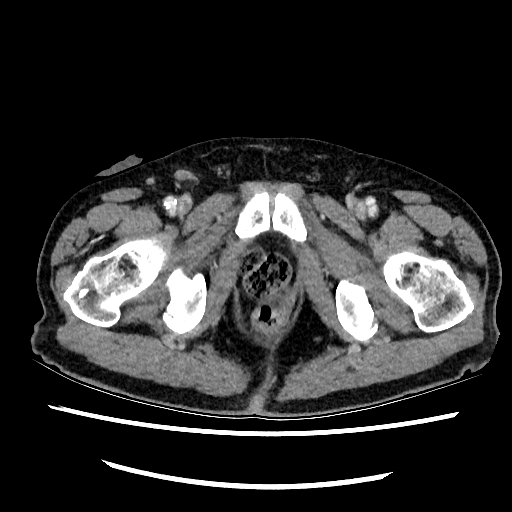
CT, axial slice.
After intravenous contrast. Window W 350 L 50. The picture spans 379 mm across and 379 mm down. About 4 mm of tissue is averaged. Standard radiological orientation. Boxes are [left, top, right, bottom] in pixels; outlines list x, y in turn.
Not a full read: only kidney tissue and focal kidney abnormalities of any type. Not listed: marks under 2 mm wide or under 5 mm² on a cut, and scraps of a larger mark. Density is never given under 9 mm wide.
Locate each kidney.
This slice is about 21 cm below the level of the kidneys and shows no kidney.
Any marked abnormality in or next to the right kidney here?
No.
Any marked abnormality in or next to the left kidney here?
No.